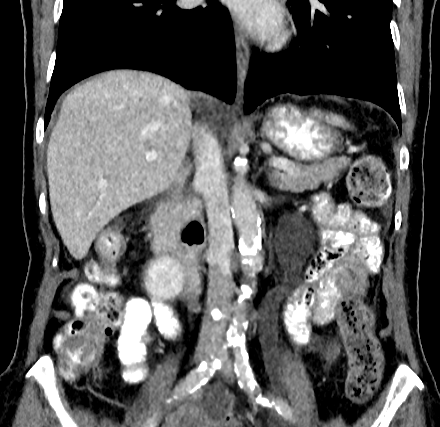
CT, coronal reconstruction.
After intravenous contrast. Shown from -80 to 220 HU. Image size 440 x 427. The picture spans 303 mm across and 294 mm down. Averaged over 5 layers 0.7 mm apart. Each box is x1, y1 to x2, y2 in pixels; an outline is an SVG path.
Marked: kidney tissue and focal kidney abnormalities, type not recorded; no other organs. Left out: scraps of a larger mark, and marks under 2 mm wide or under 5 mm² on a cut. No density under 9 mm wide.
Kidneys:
Right kidney x1=141 y1=257 x2=183 y2=299. The left kidney is not seen on this cut.
The right kidney shows no marked focal abnormality here.